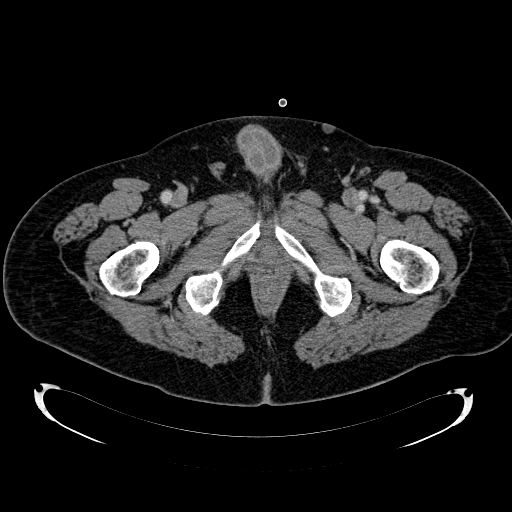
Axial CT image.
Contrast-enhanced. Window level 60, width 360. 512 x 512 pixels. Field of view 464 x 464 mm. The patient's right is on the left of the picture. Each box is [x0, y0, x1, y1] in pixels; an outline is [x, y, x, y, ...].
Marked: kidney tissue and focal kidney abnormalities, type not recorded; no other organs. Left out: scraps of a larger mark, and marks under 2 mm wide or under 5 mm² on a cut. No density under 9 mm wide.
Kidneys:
The slice lies below the level of the kidneys, by about 24 cm; no kidney tissue is cut.